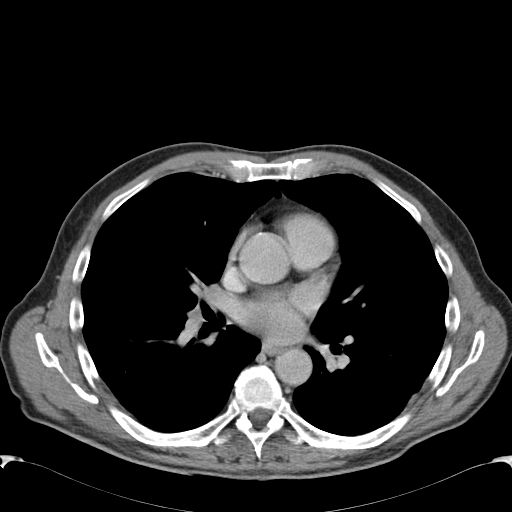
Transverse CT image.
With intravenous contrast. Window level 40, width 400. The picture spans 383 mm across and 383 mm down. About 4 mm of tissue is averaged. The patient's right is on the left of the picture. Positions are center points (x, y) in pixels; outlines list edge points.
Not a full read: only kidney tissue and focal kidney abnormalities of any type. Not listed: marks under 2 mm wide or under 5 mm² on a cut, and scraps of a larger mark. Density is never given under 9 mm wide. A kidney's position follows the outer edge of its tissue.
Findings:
This slice is about 12 cm above the level of the kidneys and shows no kidney.